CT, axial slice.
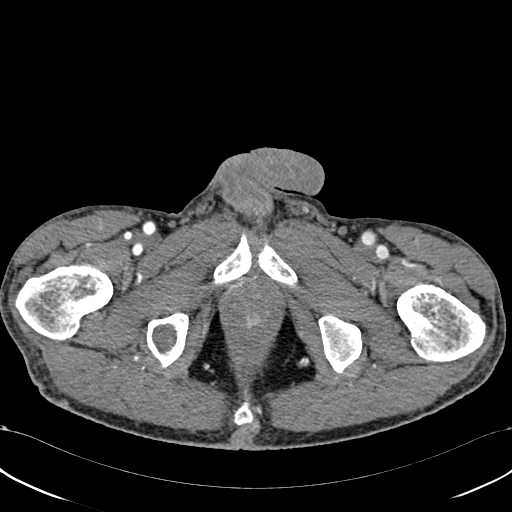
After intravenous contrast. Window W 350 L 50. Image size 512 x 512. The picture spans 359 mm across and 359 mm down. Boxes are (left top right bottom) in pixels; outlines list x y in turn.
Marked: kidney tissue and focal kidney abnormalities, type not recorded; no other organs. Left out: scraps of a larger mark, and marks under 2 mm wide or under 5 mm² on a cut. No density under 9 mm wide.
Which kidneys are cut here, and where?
This slice is about 19 cm below the level of the kidney and shows no kidney.
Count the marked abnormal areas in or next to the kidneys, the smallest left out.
None.